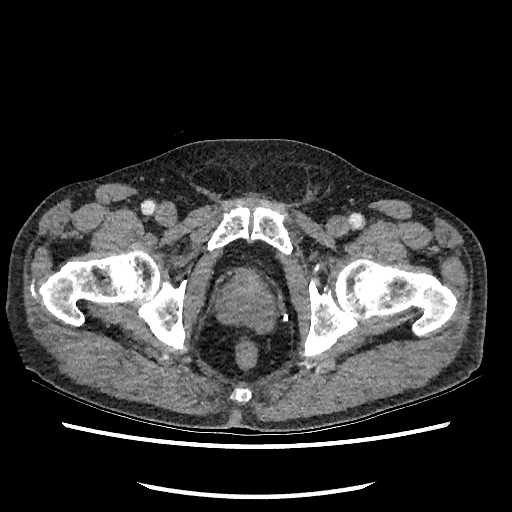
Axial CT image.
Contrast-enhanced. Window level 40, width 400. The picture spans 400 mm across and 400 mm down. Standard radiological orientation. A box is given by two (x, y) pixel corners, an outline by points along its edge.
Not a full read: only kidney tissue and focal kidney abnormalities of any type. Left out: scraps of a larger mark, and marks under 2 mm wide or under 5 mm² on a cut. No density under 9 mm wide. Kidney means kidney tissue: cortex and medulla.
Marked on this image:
This slice is about 20 cm below the level of the kidneys and shows no kidney.